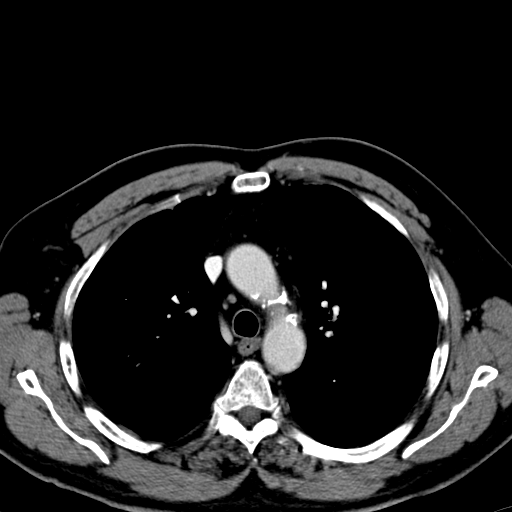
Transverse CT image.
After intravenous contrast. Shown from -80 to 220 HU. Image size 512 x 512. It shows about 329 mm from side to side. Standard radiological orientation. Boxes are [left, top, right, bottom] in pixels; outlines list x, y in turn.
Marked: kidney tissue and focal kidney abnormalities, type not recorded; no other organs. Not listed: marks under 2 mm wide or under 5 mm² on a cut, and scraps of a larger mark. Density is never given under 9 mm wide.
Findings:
This slice is about 15 cm above the level of the kidneys and shows no kidney.